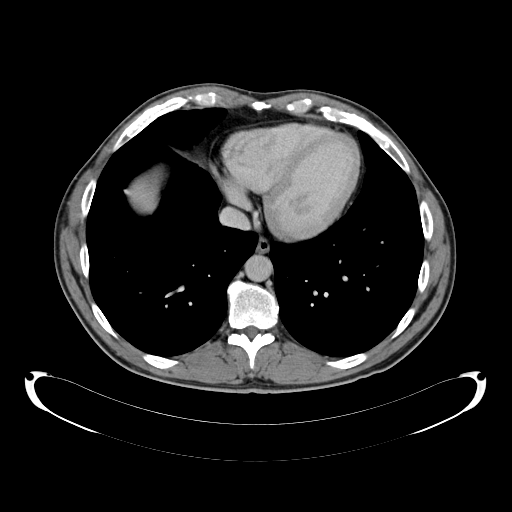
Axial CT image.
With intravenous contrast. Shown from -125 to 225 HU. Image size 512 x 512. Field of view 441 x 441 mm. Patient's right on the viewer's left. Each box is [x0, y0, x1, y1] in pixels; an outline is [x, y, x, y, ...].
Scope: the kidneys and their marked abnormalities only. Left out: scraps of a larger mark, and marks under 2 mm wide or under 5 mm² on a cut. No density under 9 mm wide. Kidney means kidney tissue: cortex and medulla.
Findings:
This slice is about 7 cm above the level of the kidneys and shows no kidney.